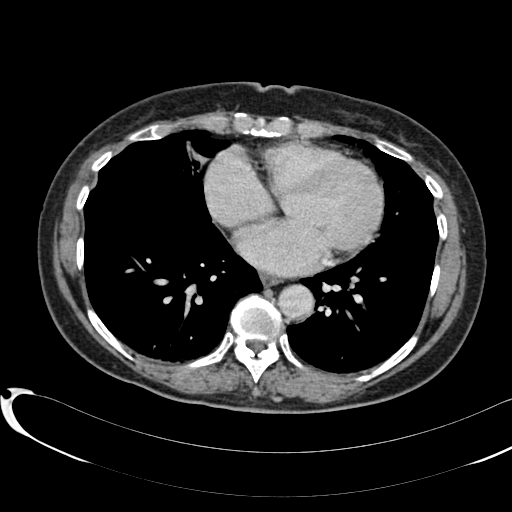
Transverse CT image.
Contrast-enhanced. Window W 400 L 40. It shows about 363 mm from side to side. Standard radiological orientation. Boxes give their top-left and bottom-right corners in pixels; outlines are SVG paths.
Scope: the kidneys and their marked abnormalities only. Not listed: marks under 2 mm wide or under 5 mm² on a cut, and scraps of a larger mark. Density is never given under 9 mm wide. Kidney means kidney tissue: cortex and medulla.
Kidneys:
This slice is roughly 9 cm above the level of the kidneys and shows no kidney.